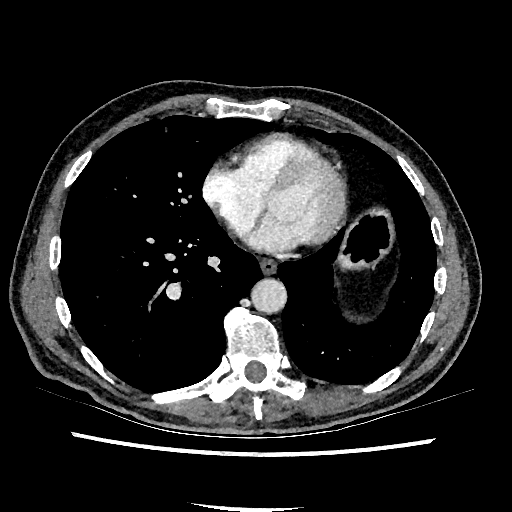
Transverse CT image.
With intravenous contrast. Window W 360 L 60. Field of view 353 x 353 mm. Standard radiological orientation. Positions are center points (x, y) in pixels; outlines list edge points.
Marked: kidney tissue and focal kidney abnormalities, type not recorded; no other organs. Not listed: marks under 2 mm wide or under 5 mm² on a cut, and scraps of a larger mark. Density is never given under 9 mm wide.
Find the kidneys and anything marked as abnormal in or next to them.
This slice is about 7 cm above the level of the kidneys and shows no kidney.